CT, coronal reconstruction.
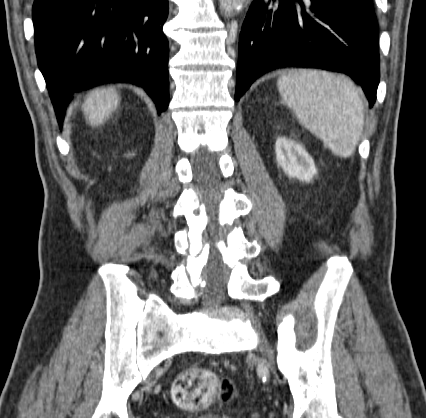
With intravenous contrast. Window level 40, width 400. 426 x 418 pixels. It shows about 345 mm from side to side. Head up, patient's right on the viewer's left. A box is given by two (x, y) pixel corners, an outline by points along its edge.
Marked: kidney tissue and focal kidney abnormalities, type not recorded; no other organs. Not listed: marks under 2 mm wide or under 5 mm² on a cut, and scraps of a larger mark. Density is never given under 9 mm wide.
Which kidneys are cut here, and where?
No right kidney on this image. Left kidney (274, 133)-(319, 185).
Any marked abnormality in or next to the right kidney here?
No.
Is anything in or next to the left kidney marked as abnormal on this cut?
No. No focal abnormality is marked in the left kidney on this image.